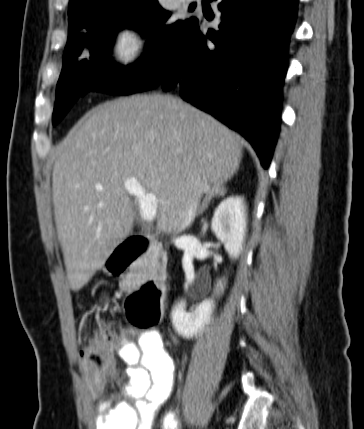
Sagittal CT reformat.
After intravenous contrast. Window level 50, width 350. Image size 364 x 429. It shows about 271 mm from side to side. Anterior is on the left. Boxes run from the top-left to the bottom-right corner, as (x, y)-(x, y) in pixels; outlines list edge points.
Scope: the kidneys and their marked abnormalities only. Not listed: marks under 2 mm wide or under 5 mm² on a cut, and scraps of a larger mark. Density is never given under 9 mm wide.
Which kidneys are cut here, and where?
Right kidney tissue: in two parts, outline (221, 278) (225, 280) (224, 290) (220, 296) (216, 298) (216, 308) (214, 310) (212, 320) (204, 332) (200, 336) (195, 337) (193, 339) (185, 339) (178, 336) (171, 324) (171, 311) (174, 305) (177, 303) (177, 301) (185, 301) (186, 307) (189, 309) (195, 306) (201, 301) (213, 295) (216, 283) and outline (229, 196) (243, 196) (247, 204) (247, 235) (245, 237) (243, 251) (237, 258) (231, 258) (226, 252) (224, 246) (217, 240) (212, 230) (212, 219) (216, 208) (222, 200).
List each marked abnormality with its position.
The right kidney shows no marked focal abnormality here.